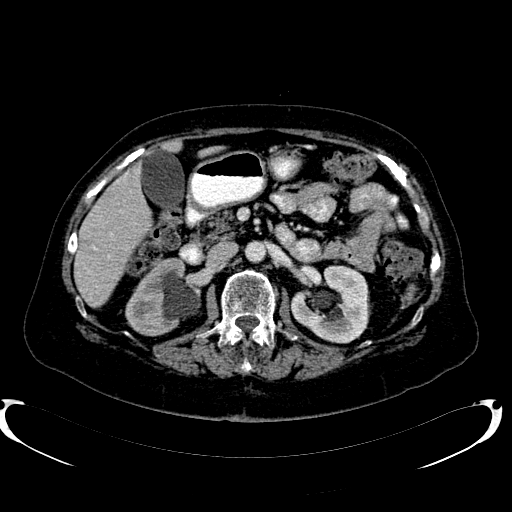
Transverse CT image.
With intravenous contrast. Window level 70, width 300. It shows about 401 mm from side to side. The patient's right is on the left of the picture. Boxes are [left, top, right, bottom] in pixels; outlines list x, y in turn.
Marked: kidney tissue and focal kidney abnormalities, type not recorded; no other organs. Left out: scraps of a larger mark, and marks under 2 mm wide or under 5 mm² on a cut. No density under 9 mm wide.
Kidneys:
Right kidney tissue: outline [168, 258, 179, 259, 181, 262, 184, 262, 185, 271, 183, 277, 176, 277, 174, 280, 168, 280, 163, 286, 163, 299, 161, 302, 160, 308, 167, 318, 171, 320, 174, 319, 178, 322, 176, 327, 171, 329, 165, 335, 142, 335, 130, 326, 125, 314, 126, 305, 128, 304, 128, 301, 132, 296, 135, 287, 138, 285, 140, 280, 151, 270, 154, 264, 159, 262, 161, 259], cut through its interpolar region. Left kidney tissue: outline [331, 266, 343, 266, 355, 269, 357, 272, 364, 276, 366, 284, 368, 285, 368, 326, 366, 327, 363, 335, 357, 338, 356, 340, 347, 343, 338, 343, 323, 340, 322, 338, 315, 335, 311, 329, 304, 326, 298, 320, 296, 320, 291, 310, 292, 299, 294, 298, 297, 292, 304, 292, 305, 303, 314, 313, 324, 315, 327, 319, 335, 319, 340, 318, 342, 316, 342, 296, 339, 292, 331, 289, 327, 285, 326, 278, 324, 277, 324, 271, 326, 270, 326, 268], cut through its interpolar region.
No focal abnormality is marked in either kidney on this image.